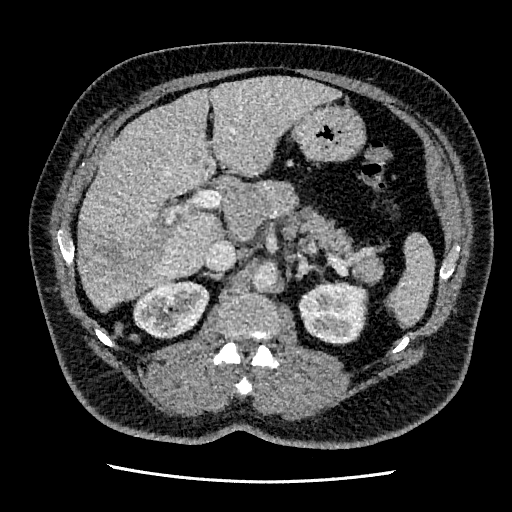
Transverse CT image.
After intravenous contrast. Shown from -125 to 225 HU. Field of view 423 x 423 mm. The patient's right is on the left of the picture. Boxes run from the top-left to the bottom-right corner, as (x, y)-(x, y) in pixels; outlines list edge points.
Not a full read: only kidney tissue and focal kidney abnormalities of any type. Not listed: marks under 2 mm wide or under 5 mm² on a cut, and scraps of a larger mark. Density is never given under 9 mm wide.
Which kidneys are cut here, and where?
The right renal parenchyma is at (132, 280)-(211, 340), cut through its upper pole. The left renal parenchyma is at (298, 281)-(369, 347), at the level of its upper pole.
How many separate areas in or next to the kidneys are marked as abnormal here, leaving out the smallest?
None.
No focal abnormality is marked in either kidney on this image.